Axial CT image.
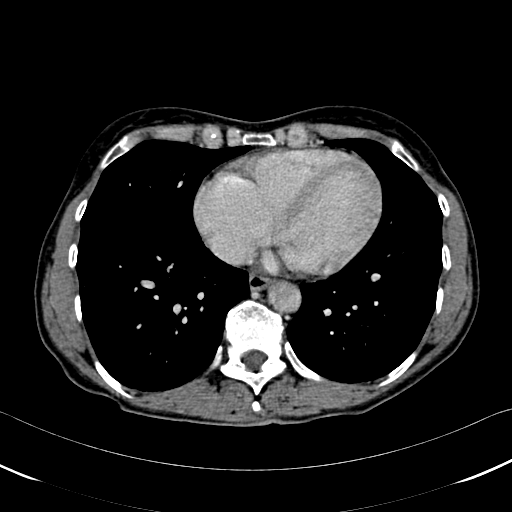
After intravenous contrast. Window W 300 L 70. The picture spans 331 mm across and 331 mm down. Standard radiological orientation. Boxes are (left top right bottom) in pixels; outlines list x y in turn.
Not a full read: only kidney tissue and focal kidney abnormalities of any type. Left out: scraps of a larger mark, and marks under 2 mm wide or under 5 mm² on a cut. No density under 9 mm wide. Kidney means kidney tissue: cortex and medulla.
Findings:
The slice lies above the level of the kidneys, by roughly 8 cm; no kidney tissue is cut.